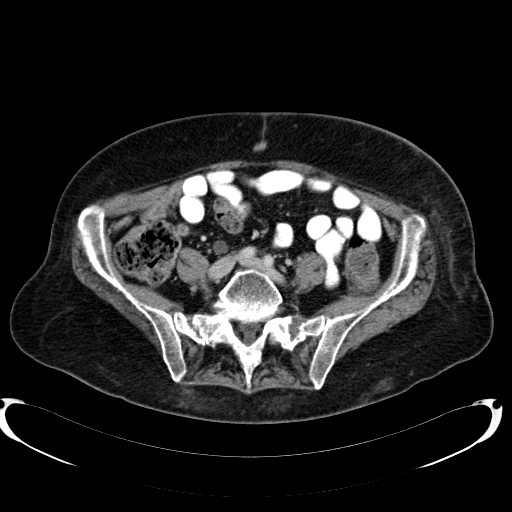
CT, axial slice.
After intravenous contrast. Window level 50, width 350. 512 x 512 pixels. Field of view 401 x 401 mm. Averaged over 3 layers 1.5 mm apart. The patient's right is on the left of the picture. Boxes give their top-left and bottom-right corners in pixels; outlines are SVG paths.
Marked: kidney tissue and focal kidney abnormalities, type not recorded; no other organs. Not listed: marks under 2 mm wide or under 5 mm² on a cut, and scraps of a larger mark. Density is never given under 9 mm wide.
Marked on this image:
No kidney is on this slice, which lies roughly 4 cm below the level of the kidneys.